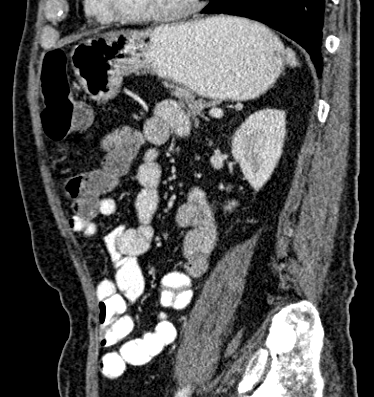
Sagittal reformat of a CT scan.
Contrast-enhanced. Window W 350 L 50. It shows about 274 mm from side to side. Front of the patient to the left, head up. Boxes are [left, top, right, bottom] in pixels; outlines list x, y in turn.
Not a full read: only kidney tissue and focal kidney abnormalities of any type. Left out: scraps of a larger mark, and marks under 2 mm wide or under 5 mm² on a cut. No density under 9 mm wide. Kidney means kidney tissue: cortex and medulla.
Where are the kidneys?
Left kidney tissue: [230, 107, 288, 192].
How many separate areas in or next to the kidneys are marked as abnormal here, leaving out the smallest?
None.
No focal abnormality is marked in the left kidney on this image.